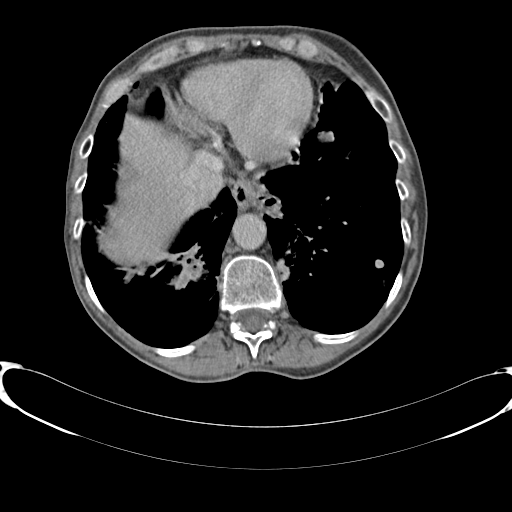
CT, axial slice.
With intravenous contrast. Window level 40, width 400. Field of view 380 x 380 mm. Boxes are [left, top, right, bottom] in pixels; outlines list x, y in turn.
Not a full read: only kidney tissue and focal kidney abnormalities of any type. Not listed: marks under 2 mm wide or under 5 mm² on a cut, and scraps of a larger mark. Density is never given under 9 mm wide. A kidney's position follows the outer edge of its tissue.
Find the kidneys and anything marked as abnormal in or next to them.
No kidney is on this slice, which lies less than 3 cm above the level of the kidneys.